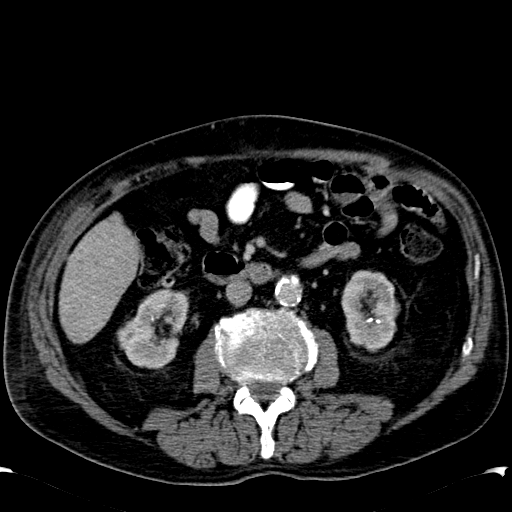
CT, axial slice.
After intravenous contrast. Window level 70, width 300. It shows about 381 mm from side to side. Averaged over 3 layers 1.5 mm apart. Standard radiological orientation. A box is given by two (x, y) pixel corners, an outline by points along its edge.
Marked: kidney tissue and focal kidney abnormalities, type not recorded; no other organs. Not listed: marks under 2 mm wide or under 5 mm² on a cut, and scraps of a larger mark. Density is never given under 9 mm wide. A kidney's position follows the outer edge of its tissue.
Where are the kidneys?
Right kidney tissue: outline (160, 289) (171, 289) (185, 294) (189, 300) (188, 315) (179, 334) (171, 332) (171, 325) (174, 319) (176, 319) (173, 318) (170, 313) (166, 312) (155, 319) (154, 337) (157, 340) (162, 340) (167, 337) (178, 340) (179, 347) (174, 359) (168, 365) (159, 369) (153, 369) (151, 367) (142, 368) (132, 363) (128, 359) (127, 354) (118, 342) (118, 335) (122, 328) (126, 326) (136, 315) (138, 311) (138, 306) (142, 301) (153, 293) (159, 291). Left kidney tissue: outline (358, 271) (372, 271) (384, 274) (394, 285) (395, 301) (397, 301) (400, 306) (400, 311) (396, 317) (397, 331) (393, 335) (393, 338) (390, 342) (386, 346) (377, 351) (371, 351) (356, 345) (353, 342) (349, 335) (346, 316) (342, 308) (342, 297) (345, 287) (354, 273); the slice crosses its lower pole.
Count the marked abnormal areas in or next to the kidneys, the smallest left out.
None to list on this cut.
No lesion is recorded in the right kidney on this cut.